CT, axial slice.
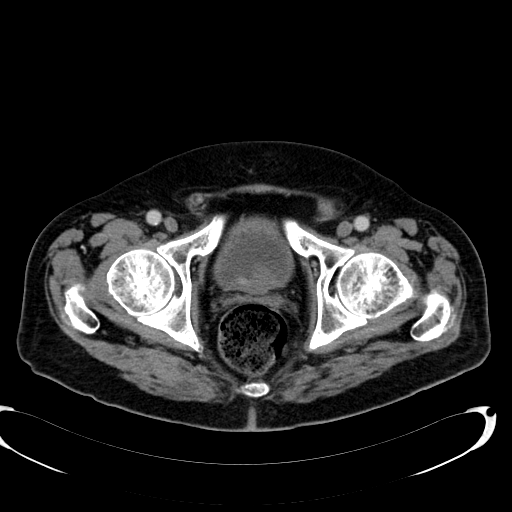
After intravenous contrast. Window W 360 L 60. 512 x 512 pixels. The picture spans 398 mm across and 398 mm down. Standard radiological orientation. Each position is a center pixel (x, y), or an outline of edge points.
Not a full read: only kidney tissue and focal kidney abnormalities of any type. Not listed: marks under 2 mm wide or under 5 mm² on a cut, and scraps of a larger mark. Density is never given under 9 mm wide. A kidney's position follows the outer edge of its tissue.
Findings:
The slice lies below the level of the kidneys, by about 19 cm; no kidney tissue is cut.